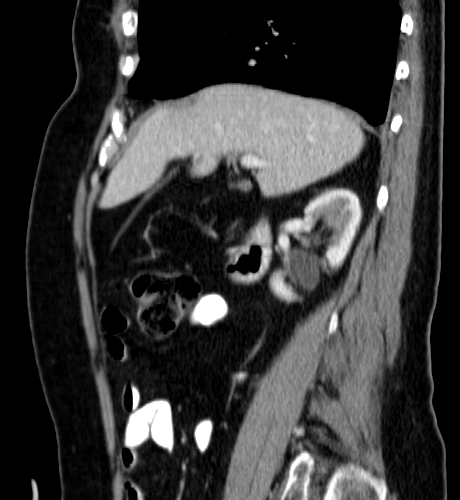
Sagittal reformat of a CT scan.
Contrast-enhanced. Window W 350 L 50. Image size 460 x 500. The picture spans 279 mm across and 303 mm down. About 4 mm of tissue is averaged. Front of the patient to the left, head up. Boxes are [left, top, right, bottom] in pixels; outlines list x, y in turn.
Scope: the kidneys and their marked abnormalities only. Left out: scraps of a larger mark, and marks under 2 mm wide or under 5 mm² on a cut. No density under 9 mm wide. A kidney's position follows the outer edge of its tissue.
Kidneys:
Right kidney tissue: in two parts, outline [276, 273, 282, 273, 282, 279, 287, 287, 292, 288, 292, 290, 295, 293, 293, 296, 288, 298, 281, 298, 276, 293, 273, 292, 271, 280, 273, 275] and outline [329, 188, 350, 189, 359, 201, 361, 214, 354, 236, 343, 259, 343, 262, 338, 268, 331, 266, 328, 258, 330, 245, 334, 236, 332, 229, 327, 224, 322, 214, 308, 214, 305, 212, 305, 208, 319, 194].
No focal abnormality is marked in the right kidney on this image.